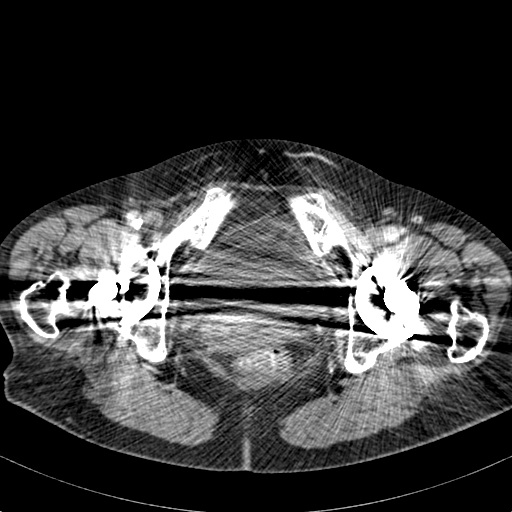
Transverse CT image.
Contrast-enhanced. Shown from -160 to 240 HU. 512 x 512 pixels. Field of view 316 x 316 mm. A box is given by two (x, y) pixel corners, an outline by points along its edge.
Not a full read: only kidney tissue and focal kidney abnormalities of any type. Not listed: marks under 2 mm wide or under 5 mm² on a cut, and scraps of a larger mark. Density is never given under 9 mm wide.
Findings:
This slice is about 18 cm below the level of the kidneys and shows no kidney.